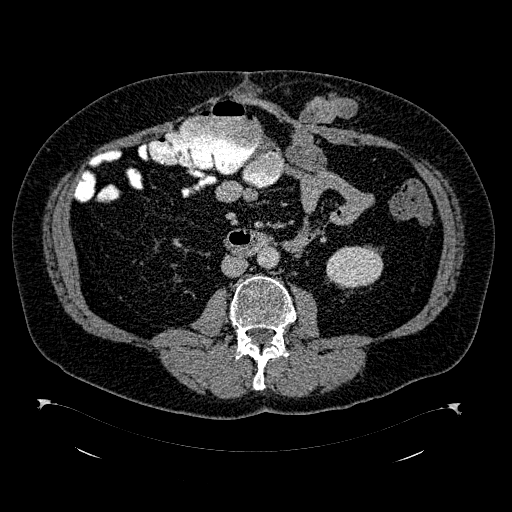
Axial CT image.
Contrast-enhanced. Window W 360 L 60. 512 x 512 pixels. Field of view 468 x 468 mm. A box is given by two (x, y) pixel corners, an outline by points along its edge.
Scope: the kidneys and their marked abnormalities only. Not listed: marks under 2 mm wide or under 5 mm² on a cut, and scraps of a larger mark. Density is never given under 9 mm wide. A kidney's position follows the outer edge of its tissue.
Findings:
The right renal parenchyma is at (169, 236)-(185, 250). Left kidney tissue: (324, 245)-(385, 289); the slice crosses its lower pole.
No focal abnormality is marked in either kidney on this image.